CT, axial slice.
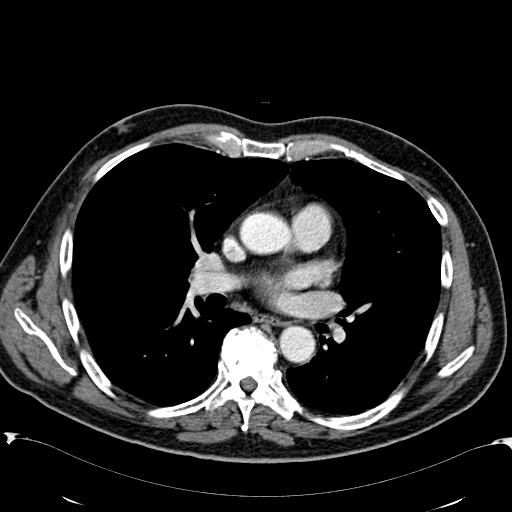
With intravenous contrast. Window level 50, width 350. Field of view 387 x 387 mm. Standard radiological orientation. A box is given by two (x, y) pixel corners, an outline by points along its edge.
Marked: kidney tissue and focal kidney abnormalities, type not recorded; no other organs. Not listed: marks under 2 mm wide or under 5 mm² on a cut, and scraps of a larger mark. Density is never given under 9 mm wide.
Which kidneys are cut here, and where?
No kidney is on this slice, which lies about 12 cm above the level of the kidneys.
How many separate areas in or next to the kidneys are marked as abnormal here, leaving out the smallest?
None.